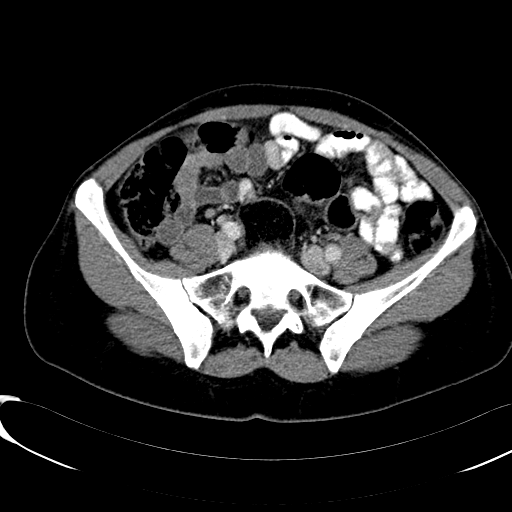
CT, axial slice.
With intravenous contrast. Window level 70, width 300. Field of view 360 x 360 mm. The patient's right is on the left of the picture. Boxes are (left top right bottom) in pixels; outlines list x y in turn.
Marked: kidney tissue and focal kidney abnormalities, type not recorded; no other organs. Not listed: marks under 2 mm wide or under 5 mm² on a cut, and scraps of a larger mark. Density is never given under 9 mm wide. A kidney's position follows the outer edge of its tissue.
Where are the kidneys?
No kidney is on this slice, which lies roughly 6 cm below the level of the kidneys.
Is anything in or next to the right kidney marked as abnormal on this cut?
No.
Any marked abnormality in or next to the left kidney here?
No.